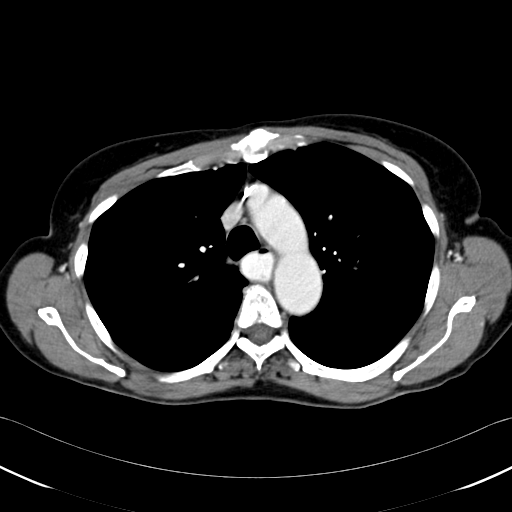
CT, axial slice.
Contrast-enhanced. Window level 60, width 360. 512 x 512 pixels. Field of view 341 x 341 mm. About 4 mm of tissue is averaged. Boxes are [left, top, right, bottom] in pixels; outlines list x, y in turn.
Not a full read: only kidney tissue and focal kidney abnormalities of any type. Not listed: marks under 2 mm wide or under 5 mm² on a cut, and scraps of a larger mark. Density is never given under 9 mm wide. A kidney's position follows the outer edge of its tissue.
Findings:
No kidney is on this slice, which lies about 15 cm above the level of the kidneys.